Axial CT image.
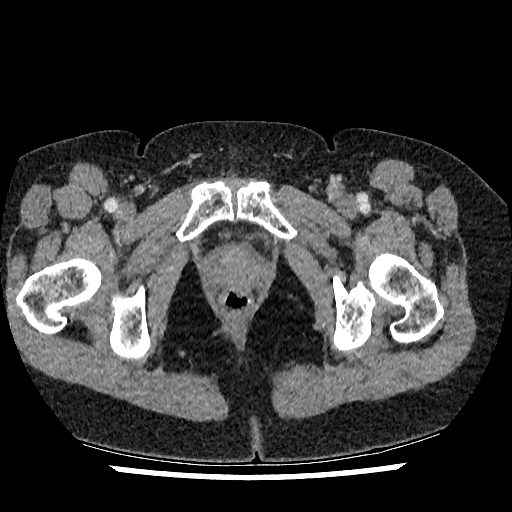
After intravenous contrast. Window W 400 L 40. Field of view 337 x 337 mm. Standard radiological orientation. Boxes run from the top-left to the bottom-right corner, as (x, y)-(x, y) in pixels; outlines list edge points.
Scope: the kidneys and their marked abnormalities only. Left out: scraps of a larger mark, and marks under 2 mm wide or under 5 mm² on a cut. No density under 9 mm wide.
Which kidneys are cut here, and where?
The slice lies below the level of the kidneys, by roughly 20 cm; no kidney tissue is cut.
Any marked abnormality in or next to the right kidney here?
No.
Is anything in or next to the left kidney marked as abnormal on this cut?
No.